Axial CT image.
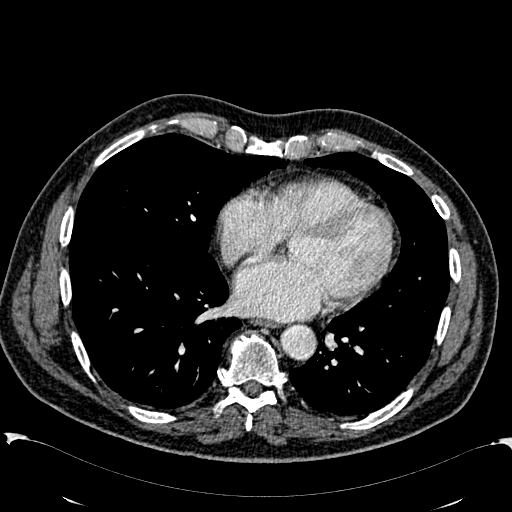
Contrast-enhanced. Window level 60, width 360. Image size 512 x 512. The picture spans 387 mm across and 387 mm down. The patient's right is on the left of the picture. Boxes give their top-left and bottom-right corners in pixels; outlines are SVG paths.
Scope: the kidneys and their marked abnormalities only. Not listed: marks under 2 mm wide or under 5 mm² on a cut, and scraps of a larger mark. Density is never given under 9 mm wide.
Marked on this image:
The slice lies above the level of the kidneys, by roughly 8 cm; no kidney tissue is cut.